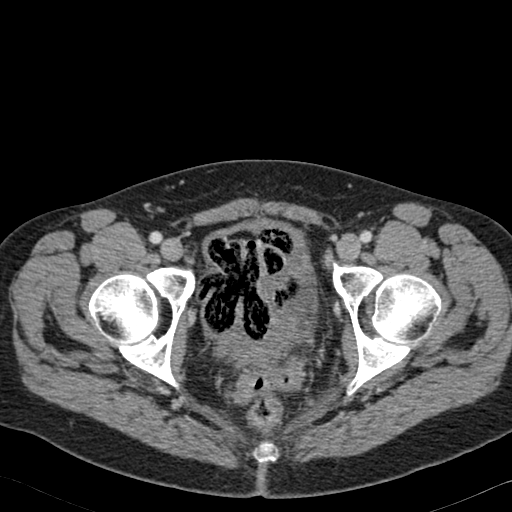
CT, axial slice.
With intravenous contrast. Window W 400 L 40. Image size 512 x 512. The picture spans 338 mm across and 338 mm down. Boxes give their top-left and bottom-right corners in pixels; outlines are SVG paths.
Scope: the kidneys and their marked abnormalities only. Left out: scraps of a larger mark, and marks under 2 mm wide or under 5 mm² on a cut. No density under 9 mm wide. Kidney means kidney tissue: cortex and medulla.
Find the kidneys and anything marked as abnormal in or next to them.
This slice is about 16 cm below the level of the kidneys and shows no kidney.